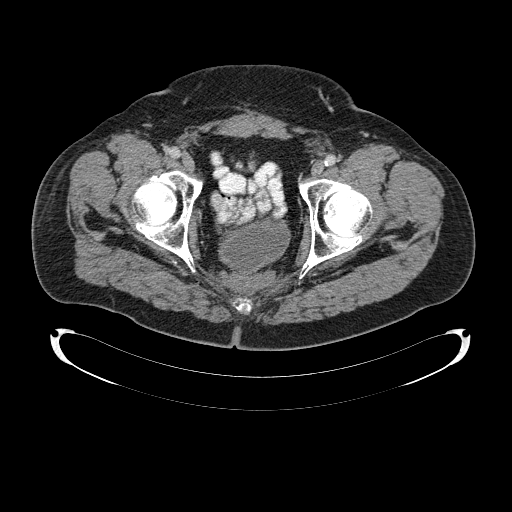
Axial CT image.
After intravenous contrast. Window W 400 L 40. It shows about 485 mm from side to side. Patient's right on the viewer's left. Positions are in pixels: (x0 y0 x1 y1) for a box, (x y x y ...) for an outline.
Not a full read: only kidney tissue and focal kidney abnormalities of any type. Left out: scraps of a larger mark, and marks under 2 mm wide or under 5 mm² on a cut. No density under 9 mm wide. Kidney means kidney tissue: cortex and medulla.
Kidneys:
The slice lies below the level of the kidneys, by about 15 cm; no kidney tissue is cut.